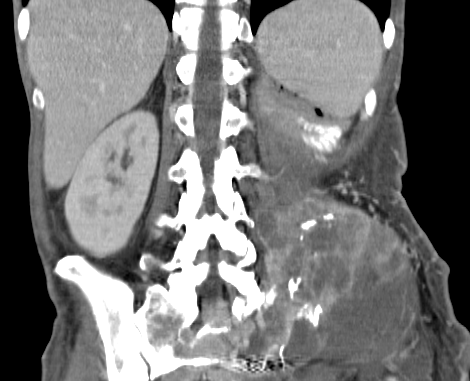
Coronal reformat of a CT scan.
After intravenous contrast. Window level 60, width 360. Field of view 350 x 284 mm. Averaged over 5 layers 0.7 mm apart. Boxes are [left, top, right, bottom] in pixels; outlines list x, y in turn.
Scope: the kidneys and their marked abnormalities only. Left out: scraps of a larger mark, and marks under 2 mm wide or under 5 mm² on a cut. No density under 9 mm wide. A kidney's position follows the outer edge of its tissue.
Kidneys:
The right renal parenchyma is at [64, 109, 161, 258]. The left kidney is not seen on this cut.
No focal abnormality is marked in the right kidney on this image.